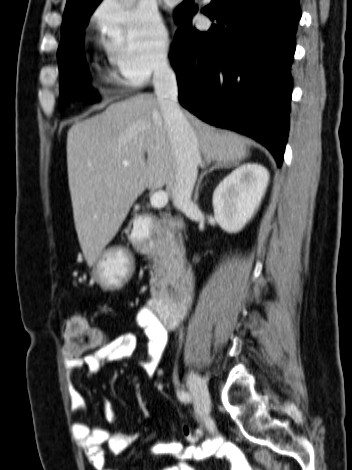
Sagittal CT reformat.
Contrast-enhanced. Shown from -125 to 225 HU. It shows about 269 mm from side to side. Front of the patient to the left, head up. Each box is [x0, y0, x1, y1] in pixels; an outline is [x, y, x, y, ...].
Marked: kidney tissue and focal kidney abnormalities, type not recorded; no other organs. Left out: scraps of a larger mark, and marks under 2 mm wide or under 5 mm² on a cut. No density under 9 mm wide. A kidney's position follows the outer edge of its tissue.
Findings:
Right kidney tissue: outline [247, 163, 258, 163, 265, 167, 268, 171, 269, 181, 267, 189, 254, 215, 246, 225, 239, 231, 230, 233, 224, 231, 216, 221, 215, 211, 213, 209, 213, 194, 216, 188, 225, 178, 238, 167].
No focal abnormality is marked in the right kidney on this image.